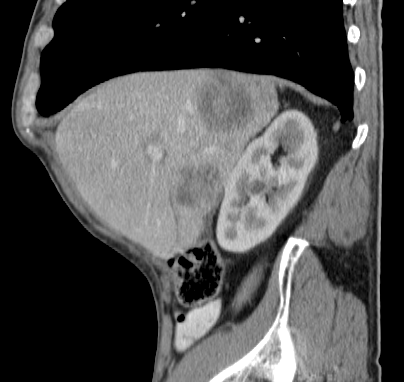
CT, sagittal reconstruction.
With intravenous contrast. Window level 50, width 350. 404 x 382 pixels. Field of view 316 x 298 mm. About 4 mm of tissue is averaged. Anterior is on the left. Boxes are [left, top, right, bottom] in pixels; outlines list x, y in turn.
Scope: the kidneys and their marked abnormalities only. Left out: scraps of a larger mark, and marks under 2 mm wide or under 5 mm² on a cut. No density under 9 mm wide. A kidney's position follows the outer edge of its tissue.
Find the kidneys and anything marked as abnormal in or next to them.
Right kidney tissue: outline [288, 108, 298, 108, 298, 110, 301, 111, 307, 117, 312, 124, 317, 137, 317, 161, 305, 184, 303, 193, 294, 208, 287, 215, 284, 221, 281, 223, 268, 240, 265, 240, 261, 244, 258, 244, 254, 248, 243, 253, 232, 253, 225, 251, 220, 246, 217, 240, 217, 221, 222, 206, 223, 198, 225, 196, 227, 177, 236, 166, 240, 157, 248, 148, 248, 146, 257, 138, 260, 138, 278, 116].
No focal abnormality is marked in the right kidney on this image.